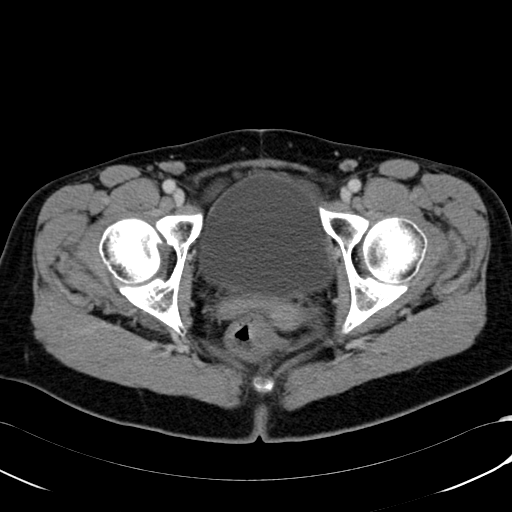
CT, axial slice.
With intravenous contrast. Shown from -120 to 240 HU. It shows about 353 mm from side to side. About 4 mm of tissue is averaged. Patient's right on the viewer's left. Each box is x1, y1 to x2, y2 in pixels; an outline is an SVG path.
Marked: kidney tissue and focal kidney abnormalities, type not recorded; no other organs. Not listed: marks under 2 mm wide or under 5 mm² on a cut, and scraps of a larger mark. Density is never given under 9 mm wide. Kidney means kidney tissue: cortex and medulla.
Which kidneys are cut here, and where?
No kidney is on this slice, which lies about 17 cm below the level of the kidneys.
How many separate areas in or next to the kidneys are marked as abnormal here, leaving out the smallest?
None.